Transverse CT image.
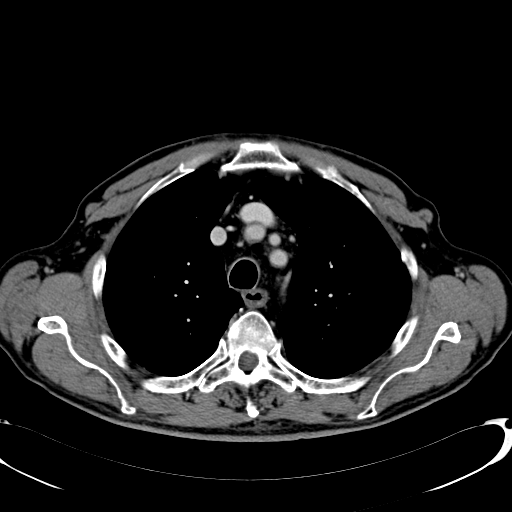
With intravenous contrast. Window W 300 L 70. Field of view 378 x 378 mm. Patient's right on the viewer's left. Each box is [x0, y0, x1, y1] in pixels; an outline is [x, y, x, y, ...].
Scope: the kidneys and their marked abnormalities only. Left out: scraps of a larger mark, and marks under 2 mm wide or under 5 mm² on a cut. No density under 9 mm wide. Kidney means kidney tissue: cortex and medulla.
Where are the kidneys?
The slice lies above the level of the kidneys, by about 24 cm; no kidney tissue is cut.
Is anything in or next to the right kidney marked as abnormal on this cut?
No.
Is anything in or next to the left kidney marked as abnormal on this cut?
No.